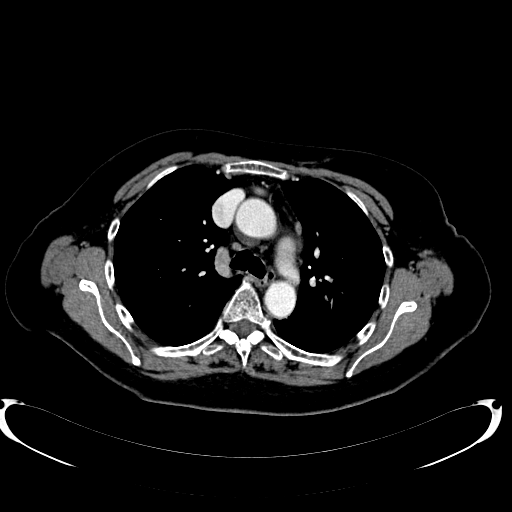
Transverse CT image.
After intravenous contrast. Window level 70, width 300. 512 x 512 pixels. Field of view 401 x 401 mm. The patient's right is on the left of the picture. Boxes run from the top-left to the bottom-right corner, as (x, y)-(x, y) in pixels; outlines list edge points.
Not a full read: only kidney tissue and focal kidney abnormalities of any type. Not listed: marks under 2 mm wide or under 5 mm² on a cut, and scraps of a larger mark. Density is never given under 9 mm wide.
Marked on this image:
This slice is about 16 cm above the level of the kidneys and shows no kidney.